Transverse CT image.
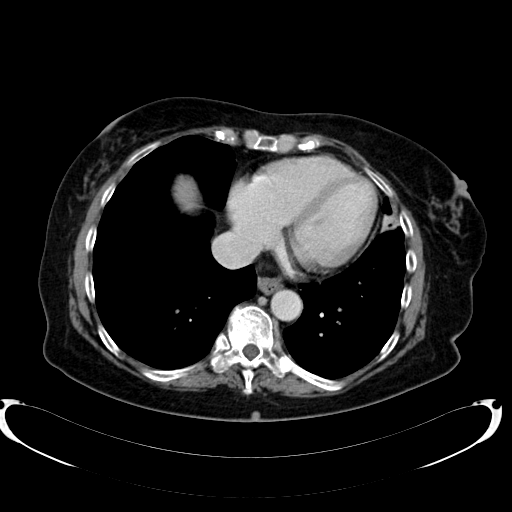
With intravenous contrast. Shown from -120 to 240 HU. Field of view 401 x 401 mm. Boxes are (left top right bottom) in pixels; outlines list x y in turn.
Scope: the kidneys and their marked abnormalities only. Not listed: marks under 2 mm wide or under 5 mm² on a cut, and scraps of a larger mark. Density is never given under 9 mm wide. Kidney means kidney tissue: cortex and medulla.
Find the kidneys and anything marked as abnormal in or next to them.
This slice is roughly 6 cm above the level of the kidneys and shows no kidney.